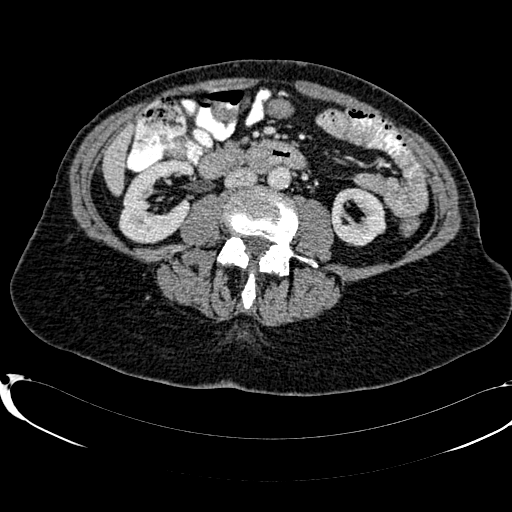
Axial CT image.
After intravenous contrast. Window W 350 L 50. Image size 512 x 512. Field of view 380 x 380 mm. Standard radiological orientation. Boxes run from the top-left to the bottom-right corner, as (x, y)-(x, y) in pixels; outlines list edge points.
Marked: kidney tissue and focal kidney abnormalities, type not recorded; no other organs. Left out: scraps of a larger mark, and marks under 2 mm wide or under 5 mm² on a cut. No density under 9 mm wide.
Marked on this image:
The right renal parenchyma is at (118, 158)-(196, 246); the slice crosses its interpolar region. The left renal parenchyma is at (331, 187)-(387, 249), cut through its lower pole.
No focal abnormality is marked in either kidney on this image.